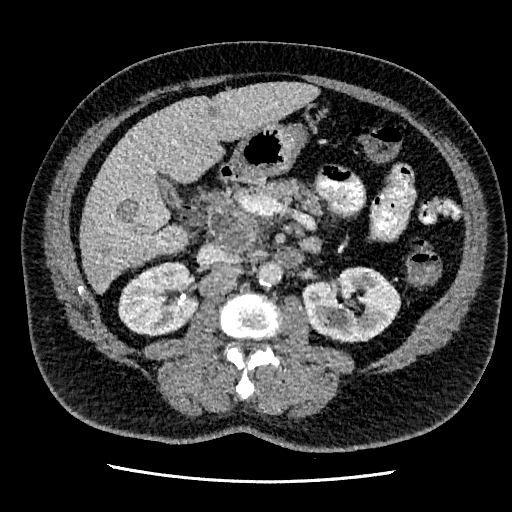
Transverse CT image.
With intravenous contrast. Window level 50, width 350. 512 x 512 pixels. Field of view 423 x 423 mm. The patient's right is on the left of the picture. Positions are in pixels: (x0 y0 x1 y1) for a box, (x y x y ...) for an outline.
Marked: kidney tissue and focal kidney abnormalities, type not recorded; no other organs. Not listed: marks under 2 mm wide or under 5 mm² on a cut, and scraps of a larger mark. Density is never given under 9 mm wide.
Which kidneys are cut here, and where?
Right kidney tissue: outline (163 263 182 264 189 272 189 283 185 288 180 291 165 294 162 297 163 298 171 304 177 303 185 299 193 299 195 301 195 306 188 321 173 332 166 335 142 335 133 331 120 319 120 297 126 286 135 276 151 267 161 265); the slice crosses its mid portion. Left kidney tissue: outline (356 267 372 269 382 276 384 276 393 285 399 294 401 306 395 320 381 334 375 336 373 339 368 341 347 343 330 338 326 335 319 333 313 328 304 303 304 291 311 284 328 282 332 286 335 294 334 300 338 309 330 310 327 314 327 318 329 320 328 325 337 325 342 328 343 325 345 325 347 322 347 318 344 315 344 310 350 310 358 317 360 317 365 310 365 306 362 301 364 295 363 291 342 290 339 281 339 276 345 270), cut through its mid portion.
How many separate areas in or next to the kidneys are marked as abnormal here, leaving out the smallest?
One.
- Abnormality of the left kidney, posteromedial part, 18 mm, at (326 308 348 329); about 30 HU inside, hypodense to the adjacent parenchyma (115 HU).
No abnormality is recorded in the right kidney on this cut.